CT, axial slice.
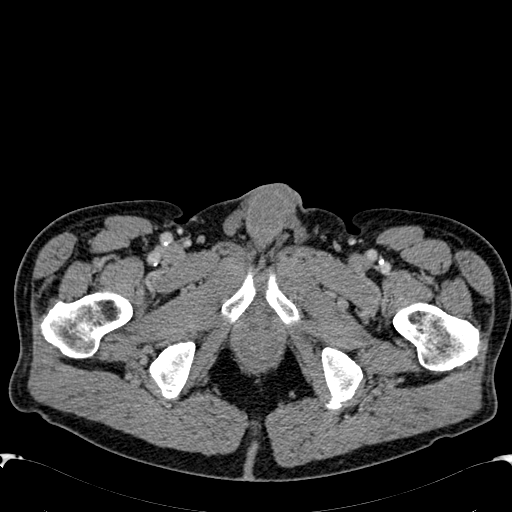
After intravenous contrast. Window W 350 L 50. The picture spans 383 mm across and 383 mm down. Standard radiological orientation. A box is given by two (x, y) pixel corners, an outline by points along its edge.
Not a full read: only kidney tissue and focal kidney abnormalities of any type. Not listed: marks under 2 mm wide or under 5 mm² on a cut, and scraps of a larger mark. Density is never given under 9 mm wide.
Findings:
This slice is about 21 cm below the level of the kidneys and shows no kidney.